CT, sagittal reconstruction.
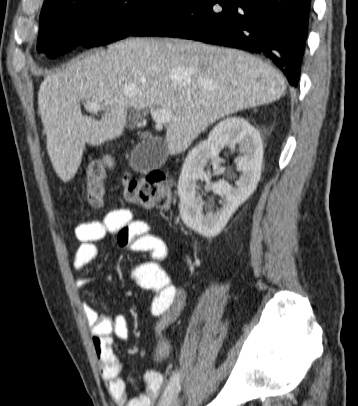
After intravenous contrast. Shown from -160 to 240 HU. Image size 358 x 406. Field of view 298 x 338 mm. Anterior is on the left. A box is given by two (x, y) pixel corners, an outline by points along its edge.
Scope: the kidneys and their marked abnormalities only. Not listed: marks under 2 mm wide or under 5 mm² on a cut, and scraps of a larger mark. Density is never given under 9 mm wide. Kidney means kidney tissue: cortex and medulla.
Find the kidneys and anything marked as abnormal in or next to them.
The right renal parenchyma is at (176, 115)-(265, 238).